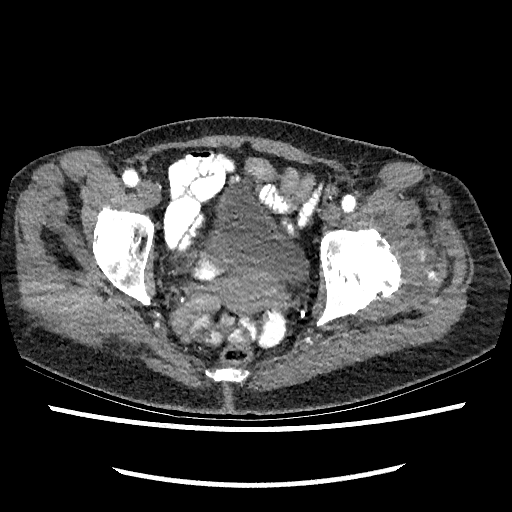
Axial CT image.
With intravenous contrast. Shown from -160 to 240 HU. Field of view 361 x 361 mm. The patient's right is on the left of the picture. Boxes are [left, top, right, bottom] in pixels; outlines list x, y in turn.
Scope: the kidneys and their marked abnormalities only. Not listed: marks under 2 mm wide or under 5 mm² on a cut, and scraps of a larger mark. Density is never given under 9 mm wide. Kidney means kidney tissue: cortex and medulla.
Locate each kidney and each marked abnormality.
The slice lies below the level of the kidneys, by about 12 cm; no kidney tissue is cut.